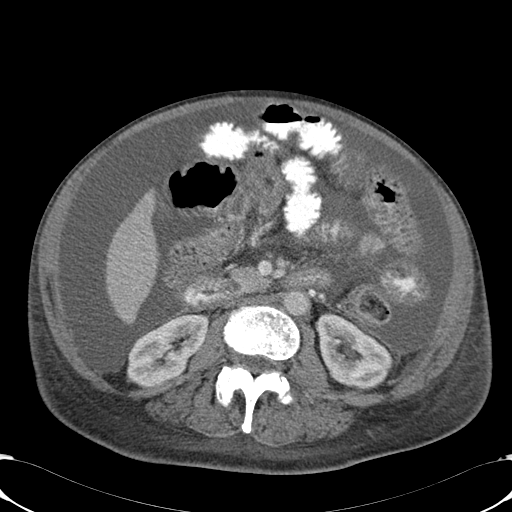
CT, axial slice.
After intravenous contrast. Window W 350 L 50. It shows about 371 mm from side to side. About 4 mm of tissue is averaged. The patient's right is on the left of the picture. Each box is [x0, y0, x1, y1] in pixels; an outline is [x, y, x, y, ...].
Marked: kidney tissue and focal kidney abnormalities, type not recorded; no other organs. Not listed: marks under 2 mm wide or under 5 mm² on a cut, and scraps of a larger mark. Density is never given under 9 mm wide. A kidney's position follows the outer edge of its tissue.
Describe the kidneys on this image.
Right kidney [126, 313, 210, 391]. The left renal parenchyma is at [315, 312, 392, 390].
No focal abnormality is marked in either kidney on this image.